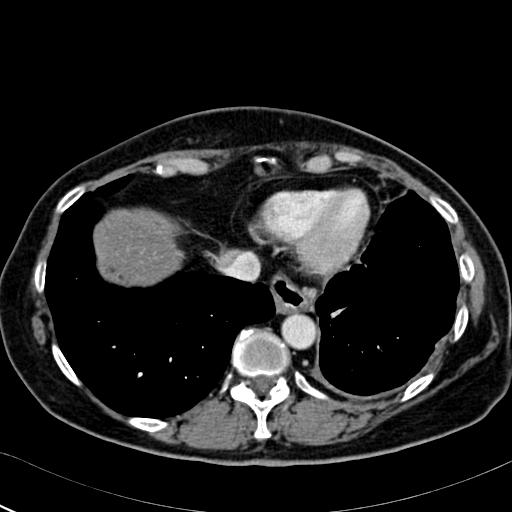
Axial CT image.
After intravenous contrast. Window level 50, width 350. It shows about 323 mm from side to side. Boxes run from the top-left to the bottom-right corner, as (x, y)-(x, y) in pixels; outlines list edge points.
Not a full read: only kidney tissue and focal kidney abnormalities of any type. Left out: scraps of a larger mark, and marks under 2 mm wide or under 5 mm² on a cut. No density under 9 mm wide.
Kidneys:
This slice is about 6 cm above the level of the kidneys and shows no kidney.